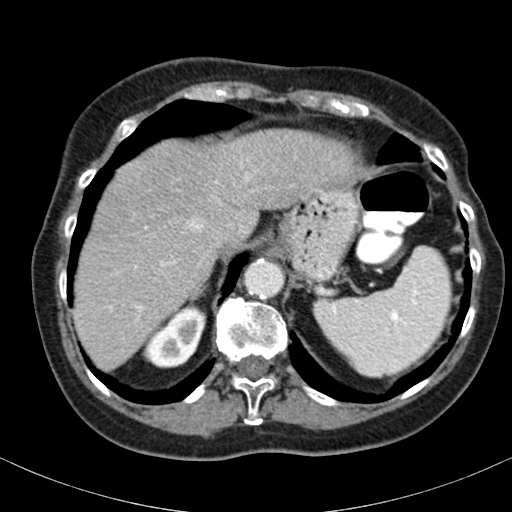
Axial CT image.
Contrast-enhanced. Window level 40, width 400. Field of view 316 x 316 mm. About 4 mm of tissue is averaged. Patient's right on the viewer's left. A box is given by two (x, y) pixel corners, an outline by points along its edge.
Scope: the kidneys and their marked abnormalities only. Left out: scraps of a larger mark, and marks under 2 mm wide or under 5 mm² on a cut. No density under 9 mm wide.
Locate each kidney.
Right kidney (144, 307)-(206, 368); the slice crosses its upper pole. No left kidney on this image.
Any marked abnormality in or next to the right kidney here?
No. No lesion is recorded in the right kidney on this cut.
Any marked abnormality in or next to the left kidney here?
No.